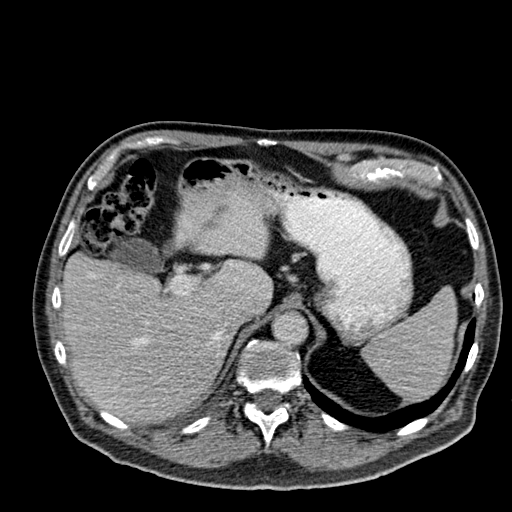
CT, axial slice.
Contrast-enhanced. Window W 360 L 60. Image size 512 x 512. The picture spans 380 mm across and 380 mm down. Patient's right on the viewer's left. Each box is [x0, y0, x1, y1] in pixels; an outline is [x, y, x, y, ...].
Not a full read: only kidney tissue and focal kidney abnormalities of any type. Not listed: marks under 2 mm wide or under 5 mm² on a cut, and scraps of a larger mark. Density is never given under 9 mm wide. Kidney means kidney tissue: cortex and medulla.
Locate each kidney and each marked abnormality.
This slice is less than 3 cm above the level of the kidney and shows no kidney.